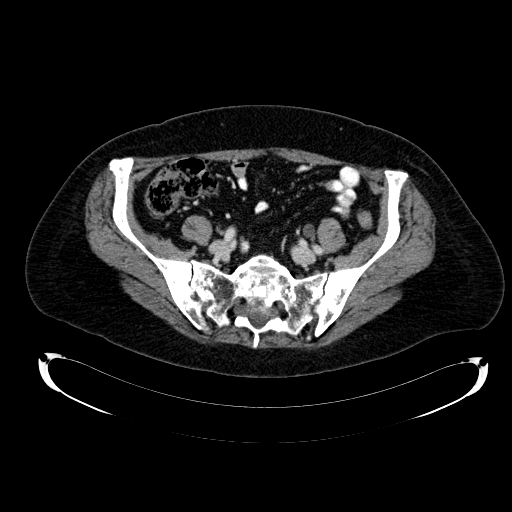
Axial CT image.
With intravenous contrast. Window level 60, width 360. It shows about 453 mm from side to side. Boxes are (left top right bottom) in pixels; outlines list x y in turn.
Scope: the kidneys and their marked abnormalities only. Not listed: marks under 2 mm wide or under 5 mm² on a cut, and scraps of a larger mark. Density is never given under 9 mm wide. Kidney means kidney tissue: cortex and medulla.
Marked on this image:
No kidney is on this slice, which lies about 6 cm below the level of the kidneys.